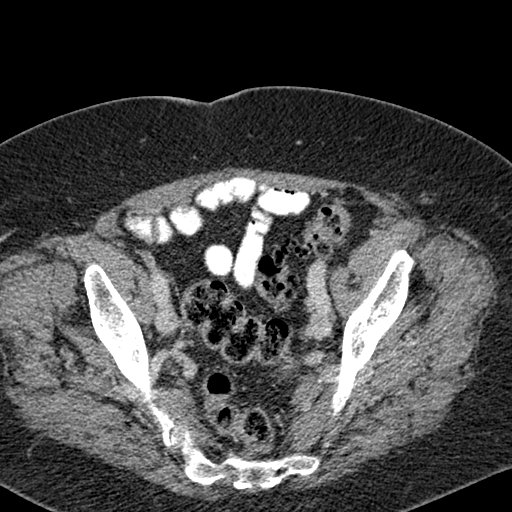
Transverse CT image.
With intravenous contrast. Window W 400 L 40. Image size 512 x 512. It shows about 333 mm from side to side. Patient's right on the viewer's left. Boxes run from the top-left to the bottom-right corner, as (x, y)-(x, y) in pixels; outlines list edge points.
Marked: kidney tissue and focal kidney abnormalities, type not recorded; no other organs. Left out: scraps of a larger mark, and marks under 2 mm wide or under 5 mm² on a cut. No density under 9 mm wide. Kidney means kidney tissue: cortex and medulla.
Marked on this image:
No kidney is on this slice, which lies about 11 cm below the level of the kidneys.